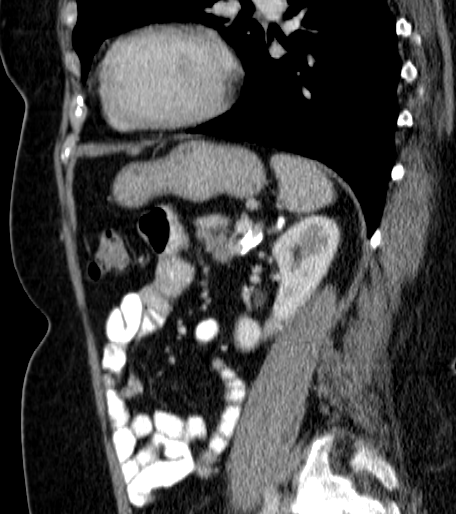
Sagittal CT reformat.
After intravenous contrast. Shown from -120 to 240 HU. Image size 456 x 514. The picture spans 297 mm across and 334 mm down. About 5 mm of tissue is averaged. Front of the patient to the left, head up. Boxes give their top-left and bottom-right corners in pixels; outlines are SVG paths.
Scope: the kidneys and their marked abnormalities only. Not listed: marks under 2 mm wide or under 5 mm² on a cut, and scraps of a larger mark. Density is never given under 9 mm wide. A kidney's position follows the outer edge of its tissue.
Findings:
The left renal parenchyma is at x1=233 y1=212 x2=342 y2=351.